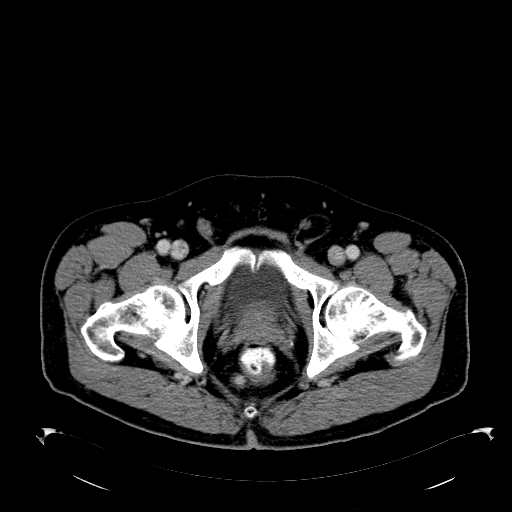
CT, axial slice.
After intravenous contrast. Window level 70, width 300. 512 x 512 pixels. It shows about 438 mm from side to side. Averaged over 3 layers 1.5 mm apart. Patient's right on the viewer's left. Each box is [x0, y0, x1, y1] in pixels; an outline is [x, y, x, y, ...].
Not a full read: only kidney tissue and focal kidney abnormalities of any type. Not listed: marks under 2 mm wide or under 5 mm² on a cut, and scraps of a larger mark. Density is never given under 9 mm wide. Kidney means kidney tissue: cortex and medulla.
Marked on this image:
No kidney is on this slice, which lies about 17 cm below the level of the kidneys.